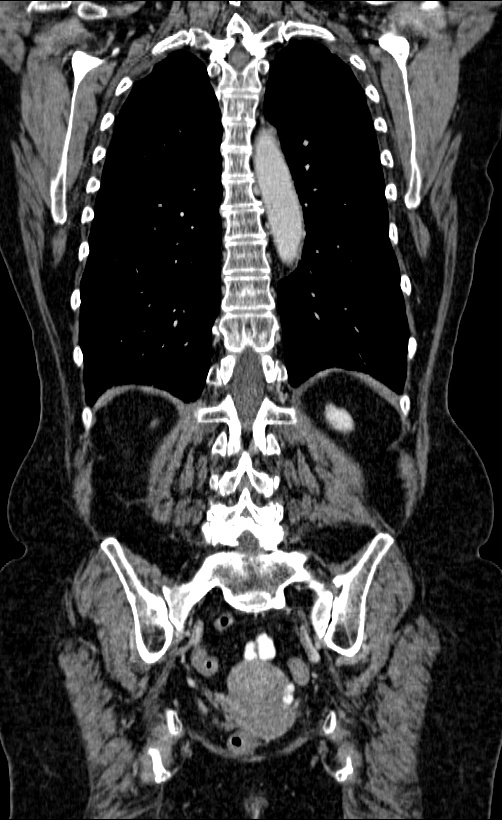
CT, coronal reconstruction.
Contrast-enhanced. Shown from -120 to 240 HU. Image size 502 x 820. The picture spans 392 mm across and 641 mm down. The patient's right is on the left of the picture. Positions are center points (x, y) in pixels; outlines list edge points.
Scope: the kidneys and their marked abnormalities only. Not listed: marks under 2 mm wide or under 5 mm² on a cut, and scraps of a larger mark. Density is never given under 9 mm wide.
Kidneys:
Right kidney center (155, 423). Left kidney tissue: outline (330, 406) (336, 409) (341, 409) (343, 411) (347, 411) (353, 422) (352, 430) (338, 430) (332, 426) (329, 422) (329, 420) (326, 417) (326, 409).
No abnormality is recorded in either kidney on this cut.